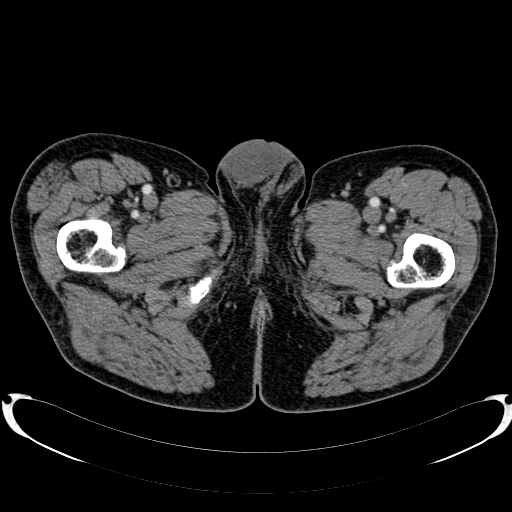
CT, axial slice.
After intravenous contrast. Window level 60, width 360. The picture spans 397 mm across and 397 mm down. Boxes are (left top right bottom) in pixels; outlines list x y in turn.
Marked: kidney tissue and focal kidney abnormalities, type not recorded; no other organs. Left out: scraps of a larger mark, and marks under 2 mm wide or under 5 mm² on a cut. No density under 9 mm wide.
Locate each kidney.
This slice is about 24 cm below the level of the kidneys and shows no kidney.
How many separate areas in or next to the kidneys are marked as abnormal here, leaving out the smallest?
None.